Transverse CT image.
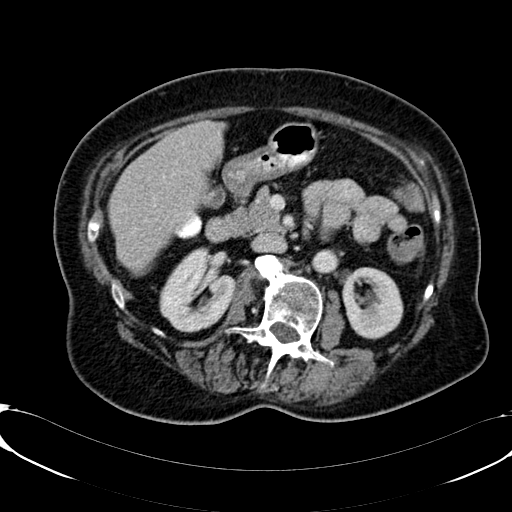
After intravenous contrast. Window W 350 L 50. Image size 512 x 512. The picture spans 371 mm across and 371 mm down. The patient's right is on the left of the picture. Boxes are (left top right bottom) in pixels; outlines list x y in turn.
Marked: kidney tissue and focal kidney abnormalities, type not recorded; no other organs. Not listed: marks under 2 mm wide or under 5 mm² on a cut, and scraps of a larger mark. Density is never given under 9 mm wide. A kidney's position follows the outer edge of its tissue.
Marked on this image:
Right kidney (158 247 237 334). Left kidney tissue: (341 265 406 342).
No focal abnormality is marked in either kidney on this image.